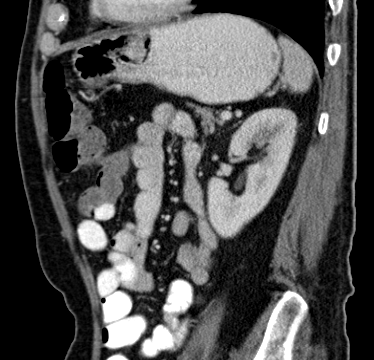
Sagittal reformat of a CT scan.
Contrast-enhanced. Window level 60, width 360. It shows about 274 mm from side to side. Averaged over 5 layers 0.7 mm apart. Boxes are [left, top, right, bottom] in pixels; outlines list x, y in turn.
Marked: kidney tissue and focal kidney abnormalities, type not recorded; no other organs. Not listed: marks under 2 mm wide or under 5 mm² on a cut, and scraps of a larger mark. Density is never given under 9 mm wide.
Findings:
Left kidney tissue: [205, 106, 299, 239].
The left kidney shows no marked abnormality here.